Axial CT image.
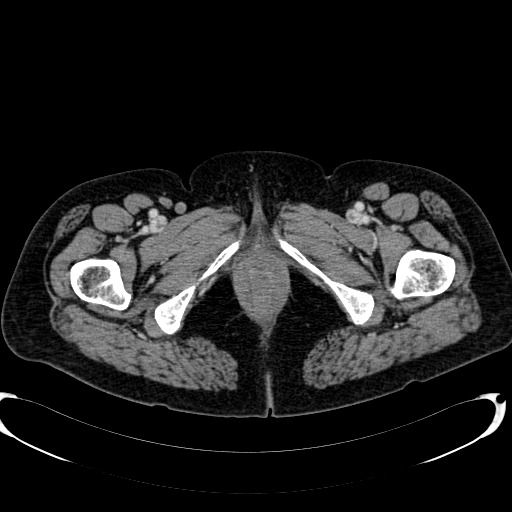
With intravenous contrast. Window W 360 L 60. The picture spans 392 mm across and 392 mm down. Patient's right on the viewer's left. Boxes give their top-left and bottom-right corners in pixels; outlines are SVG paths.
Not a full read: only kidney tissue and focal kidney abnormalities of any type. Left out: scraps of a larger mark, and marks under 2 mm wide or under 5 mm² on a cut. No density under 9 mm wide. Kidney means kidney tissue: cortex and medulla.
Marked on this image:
This slice is about 21 cm below the level of the kidneys and shows no kidney.